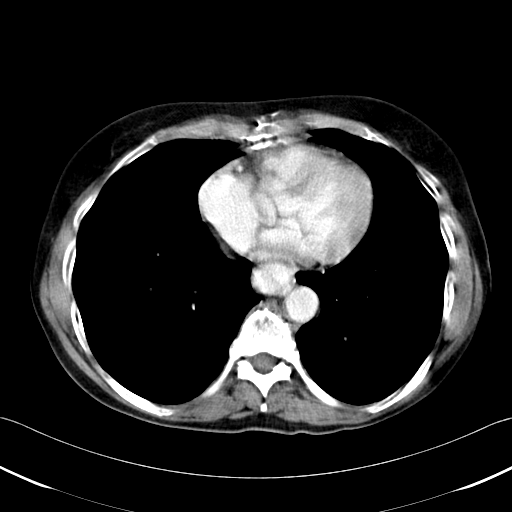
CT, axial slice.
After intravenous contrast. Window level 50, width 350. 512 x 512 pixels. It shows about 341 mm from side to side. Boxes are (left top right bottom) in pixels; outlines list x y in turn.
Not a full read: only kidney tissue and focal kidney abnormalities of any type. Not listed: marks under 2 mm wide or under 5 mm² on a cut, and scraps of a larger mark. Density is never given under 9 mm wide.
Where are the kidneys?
This slice is roughly 6 cm above the level of the kidneys and shows no kidney.
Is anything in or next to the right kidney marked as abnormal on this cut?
No.
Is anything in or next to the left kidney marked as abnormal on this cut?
No.